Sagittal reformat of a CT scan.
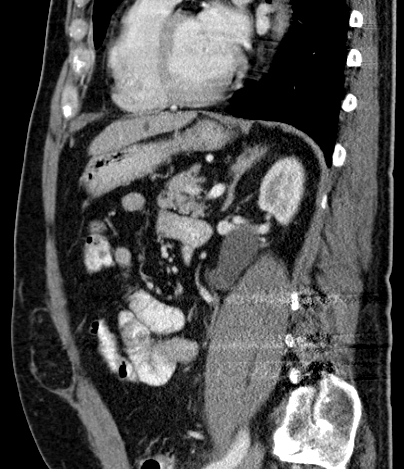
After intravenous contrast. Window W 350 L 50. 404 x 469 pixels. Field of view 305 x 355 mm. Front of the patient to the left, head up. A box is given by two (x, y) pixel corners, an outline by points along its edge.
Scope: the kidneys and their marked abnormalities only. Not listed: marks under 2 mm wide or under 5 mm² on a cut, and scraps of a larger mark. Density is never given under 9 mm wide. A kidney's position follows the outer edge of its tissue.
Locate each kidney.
Left kidney tissue: (257, 156)-(306, 226).
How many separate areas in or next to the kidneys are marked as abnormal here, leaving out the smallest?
None.
The left kidney shows no marked focal lesion here.